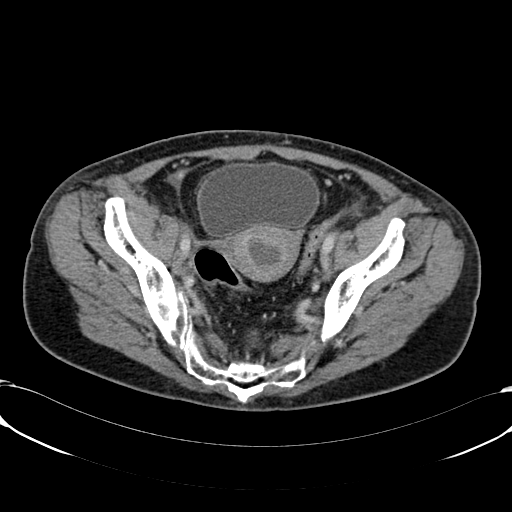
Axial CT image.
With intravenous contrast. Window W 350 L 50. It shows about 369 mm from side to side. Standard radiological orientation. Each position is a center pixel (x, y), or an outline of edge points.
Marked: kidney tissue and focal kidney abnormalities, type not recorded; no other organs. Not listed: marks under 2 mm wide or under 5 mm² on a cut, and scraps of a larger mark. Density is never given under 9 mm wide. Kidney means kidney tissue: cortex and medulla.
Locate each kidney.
No kidney is on this slice, which lies roughly 11 cm below the level of the kidneys.
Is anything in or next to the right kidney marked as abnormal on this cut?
No.
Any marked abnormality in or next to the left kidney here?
No.